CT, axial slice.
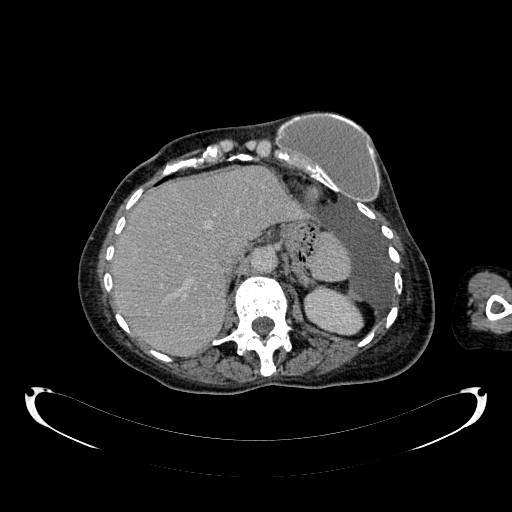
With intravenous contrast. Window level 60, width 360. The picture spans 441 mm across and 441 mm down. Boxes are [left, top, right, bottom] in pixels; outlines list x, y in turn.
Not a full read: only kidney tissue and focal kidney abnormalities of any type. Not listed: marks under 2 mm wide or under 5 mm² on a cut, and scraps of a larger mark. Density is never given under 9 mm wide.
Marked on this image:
The right kidney is not seen on this cut. Left kidney tissue: outline [319, 288, 329, 288, 347, 298, 359, 310, 363, 319, 363, 327, 354, 335, 342, 335, 333, 331, 325, 330, 310, 321, 306, 317, 305, 313, 305, 298, 310, 292], cut through its upper pole.
No focal abnormality is recorded in the left kidney on this cut.